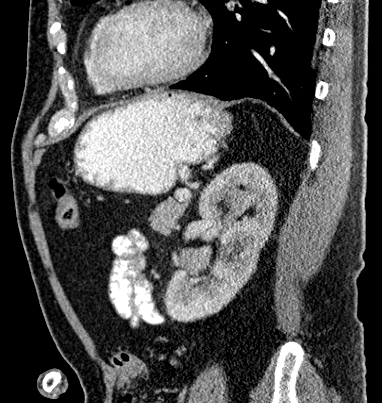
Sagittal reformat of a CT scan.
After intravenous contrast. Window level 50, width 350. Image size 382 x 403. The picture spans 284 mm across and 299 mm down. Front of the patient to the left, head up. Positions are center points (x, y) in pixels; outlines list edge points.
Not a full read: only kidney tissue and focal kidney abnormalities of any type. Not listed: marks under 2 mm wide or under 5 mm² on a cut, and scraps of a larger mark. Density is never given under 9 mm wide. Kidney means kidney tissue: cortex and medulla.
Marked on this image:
Left kidney tissue: outline (237, 163) (256, 163) (265, 169) (270, 175) (277, 193) (276, 216) (272, 231) (260, 253) (254, 273) (225, 307) (213, 315) (203, 319) (198, 319) (193, 322) (173, 321) (167, 315) (166, 304) (164, 302) (171, 278) (177, 272) (185, 272) (189, 280) (191, 277) (212, 277) (219, 249) (225, 238) (226, 234) (224, 230) (245, 218) (254, 216) (257, 212) (254, 206) (256, 197) (249, 192) (249, 189) (246, 186) (242, 186) (238, 193) (230, 198) (225, 198) (220, 203) (222, 211) (220, 217) (212, 220) (206, 220) (203, 219) (199, 214) (199, 202) (201, 196) (210, 182) (218, 174).
| Finding and side | Description | Size on this cut | Attenuation | Position |
|---|---|---|---|---|
| focal lesion, left kidney | seen only at its margin on this cut | - | - | center (233, 256) |